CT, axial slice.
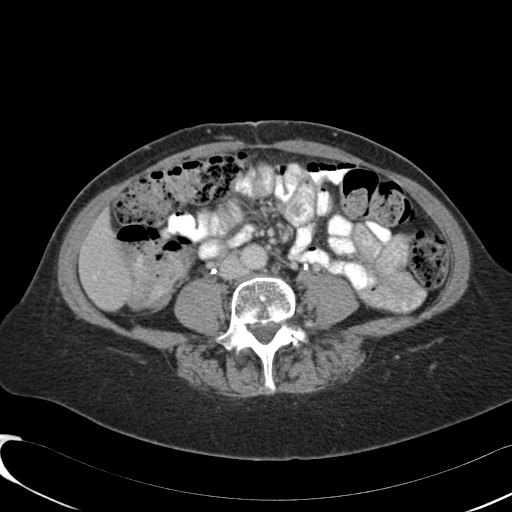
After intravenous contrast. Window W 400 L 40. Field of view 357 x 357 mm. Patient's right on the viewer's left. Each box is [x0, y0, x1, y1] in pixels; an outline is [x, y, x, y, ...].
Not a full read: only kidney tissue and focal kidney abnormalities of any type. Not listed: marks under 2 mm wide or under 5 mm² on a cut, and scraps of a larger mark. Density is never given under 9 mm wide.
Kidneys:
This slice is less than 3 cm below the level of the kidneys and shows no kidney.